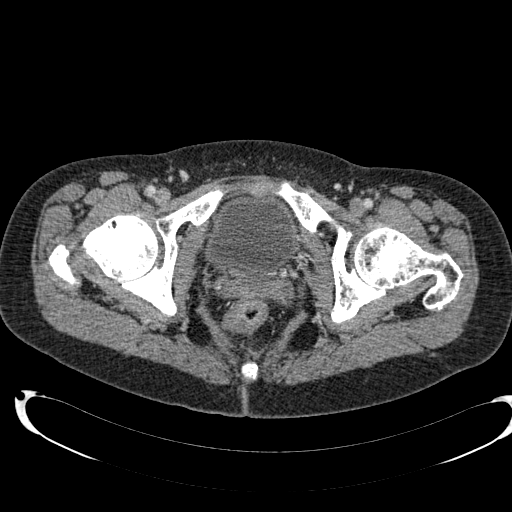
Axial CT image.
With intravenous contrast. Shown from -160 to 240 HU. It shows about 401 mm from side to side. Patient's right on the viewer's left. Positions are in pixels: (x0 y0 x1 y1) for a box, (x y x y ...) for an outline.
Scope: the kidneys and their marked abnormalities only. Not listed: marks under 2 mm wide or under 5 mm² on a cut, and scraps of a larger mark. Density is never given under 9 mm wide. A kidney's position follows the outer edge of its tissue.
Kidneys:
The slice lies below the level of the kidneys, by roughly 15 cm; no kidney tissue is cut.